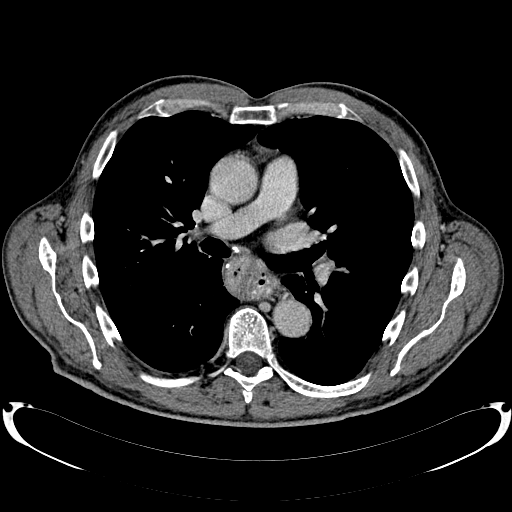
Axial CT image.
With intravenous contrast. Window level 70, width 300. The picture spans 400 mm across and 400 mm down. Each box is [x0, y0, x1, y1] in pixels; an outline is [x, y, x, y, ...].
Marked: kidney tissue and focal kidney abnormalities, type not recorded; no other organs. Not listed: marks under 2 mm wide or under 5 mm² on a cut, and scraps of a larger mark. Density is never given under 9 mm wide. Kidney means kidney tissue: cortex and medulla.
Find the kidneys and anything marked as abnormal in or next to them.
The slice lies above the level of the kidneys, by about 10 cm; no kidney tissue is cut.